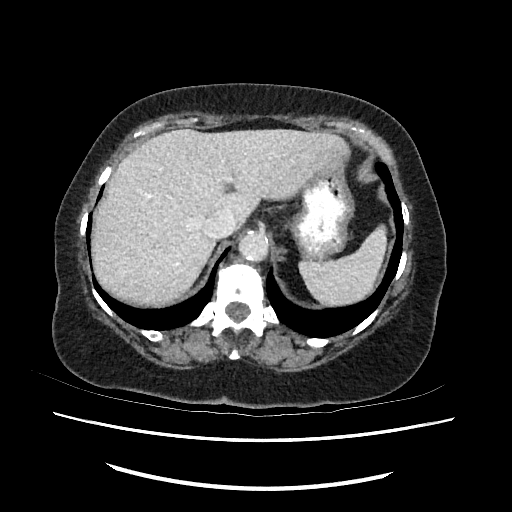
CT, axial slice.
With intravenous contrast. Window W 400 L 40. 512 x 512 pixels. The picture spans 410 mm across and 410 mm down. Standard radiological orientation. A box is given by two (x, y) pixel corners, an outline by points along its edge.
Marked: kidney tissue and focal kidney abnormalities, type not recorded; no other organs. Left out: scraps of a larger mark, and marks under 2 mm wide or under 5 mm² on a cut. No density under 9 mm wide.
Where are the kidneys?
No kidney is on this slice, which lies less than 3 cm above the level of the kidneys.
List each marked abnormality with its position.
None.